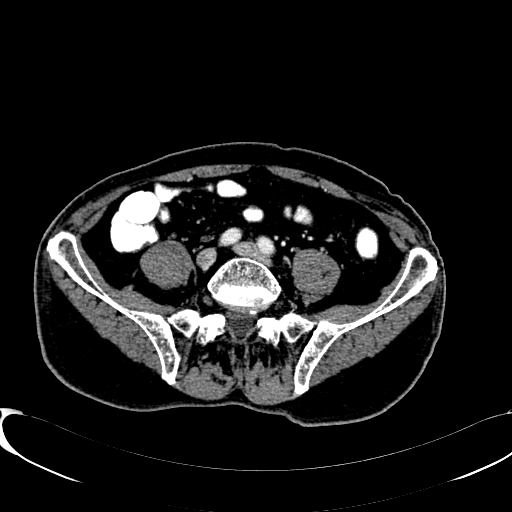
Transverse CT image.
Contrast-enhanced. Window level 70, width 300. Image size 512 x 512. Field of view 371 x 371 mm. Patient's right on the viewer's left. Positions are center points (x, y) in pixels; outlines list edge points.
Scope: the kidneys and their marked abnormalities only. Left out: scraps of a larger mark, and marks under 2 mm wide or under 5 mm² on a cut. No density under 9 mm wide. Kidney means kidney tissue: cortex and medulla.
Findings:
This slice is roughly 7 cm below the level of the kidneys and shows no kidney.